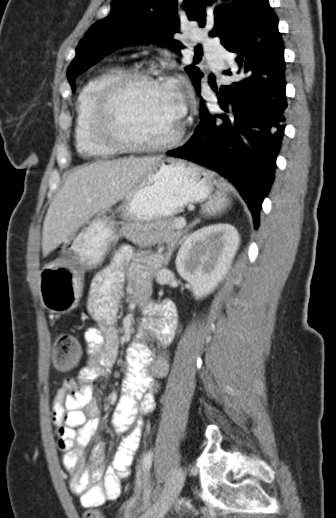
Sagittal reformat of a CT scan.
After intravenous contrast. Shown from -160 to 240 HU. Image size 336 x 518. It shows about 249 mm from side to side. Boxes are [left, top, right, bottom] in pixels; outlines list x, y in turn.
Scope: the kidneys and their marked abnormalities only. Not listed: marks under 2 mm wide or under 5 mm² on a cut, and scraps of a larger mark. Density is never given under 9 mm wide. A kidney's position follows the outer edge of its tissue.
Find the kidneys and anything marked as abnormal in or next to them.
Left kidney tissue: outline [215, 224, 232, 225, 238, 233, 239, 247, 226, 276, 219, 286, 206, 297, 197, 299, 193, 296, 189, 285, 179, 275, 175, 262, 183, 242, 190, 234, 204, 226].
No focal abnormality is marked in the left kidney on this image.